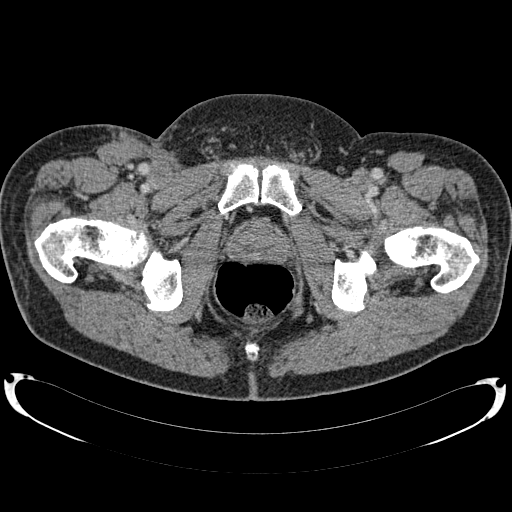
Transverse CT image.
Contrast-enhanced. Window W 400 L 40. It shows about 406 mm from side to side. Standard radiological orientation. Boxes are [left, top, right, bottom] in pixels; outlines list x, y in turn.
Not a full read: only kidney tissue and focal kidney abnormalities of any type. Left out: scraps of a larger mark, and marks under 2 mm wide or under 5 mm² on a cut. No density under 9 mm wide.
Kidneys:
The slice lies below the level of the kidneys, by about 21 cm; no kidney tissue is cut.